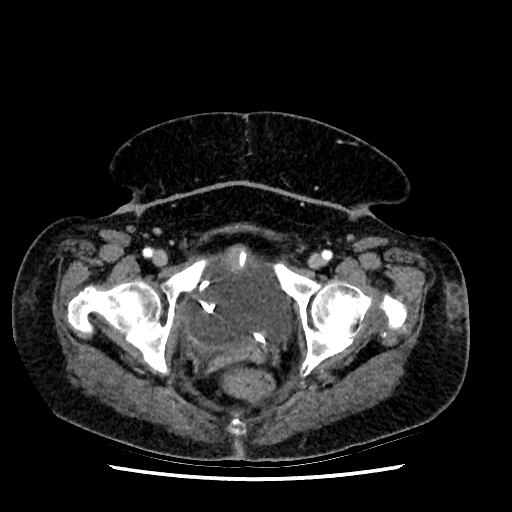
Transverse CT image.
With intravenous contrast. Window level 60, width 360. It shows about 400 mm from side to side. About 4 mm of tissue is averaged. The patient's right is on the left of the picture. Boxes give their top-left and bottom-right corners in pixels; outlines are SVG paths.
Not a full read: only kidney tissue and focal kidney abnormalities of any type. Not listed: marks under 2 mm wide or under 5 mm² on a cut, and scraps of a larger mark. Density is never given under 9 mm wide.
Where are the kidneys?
This slice is about 14 cm below the level of the kidneys and shows no kidney.
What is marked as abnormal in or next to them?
None.